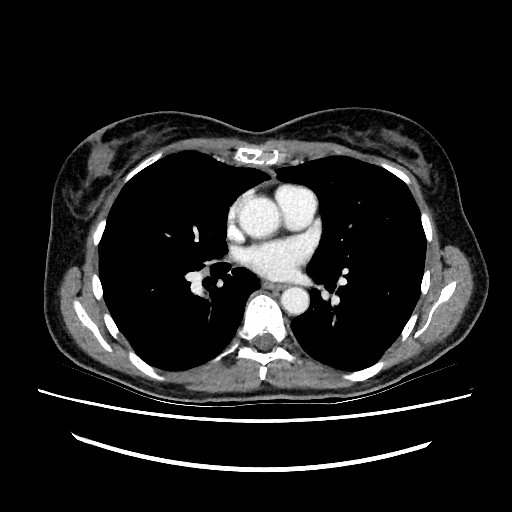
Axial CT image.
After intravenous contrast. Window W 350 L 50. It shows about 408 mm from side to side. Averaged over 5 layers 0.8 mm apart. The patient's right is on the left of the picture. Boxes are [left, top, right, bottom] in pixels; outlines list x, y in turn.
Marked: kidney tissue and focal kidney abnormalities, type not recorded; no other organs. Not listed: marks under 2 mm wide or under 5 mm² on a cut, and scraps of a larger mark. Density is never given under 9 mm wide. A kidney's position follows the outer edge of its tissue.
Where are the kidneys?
The slice lies above the level of the kidneys, by about 12 cm; no kidney tissue is cut.
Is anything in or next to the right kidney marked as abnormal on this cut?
No.
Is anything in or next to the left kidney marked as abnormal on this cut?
No.